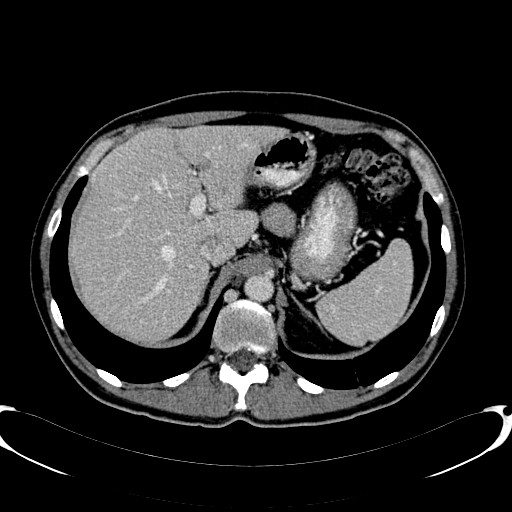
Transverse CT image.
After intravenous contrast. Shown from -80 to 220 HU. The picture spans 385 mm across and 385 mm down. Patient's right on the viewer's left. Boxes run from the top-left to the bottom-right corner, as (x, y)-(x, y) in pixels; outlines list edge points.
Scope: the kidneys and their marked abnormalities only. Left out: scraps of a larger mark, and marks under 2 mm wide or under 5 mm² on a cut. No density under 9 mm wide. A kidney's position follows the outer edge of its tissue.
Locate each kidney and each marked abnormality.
The slice lies above the level of the kidneys, by less than 3 cm; no kidney tissue is cut.